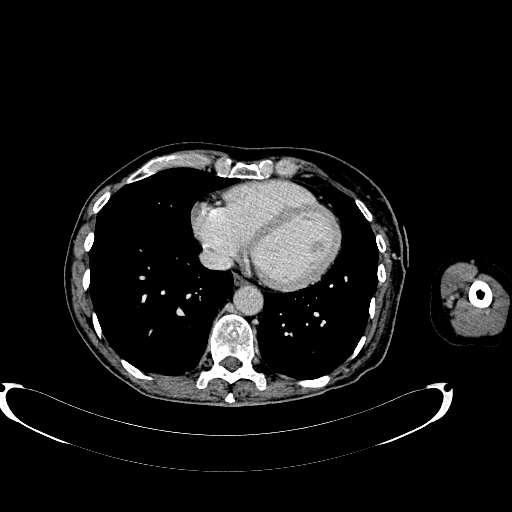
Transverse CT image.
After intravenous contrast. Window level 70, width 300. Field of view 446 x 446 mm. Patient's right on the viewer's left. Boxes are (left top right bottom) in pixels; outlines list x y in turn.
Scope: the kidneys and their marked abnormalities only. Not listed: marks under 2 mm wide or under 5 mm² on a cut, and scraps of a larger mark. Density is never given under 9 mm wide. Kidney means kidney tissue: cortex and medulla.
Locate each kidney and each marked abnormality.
No kidney is on this slice, which lies roughly 8 cm above the level of the kidneys.